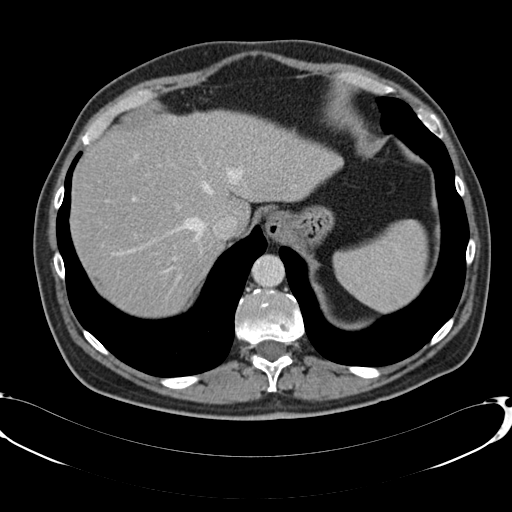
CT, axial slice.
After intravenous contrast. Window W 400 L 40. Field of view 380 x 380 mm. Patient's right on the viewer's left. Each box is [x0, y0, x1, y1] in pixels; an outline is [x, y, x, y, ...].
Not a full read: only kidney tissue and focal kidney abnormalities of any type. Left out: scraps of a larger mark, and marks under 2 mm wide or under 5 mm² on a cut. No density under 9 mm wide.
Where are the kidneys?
The slice lies above the level of the kidneys, by less than 3 cm; no kidney tissue is cut.
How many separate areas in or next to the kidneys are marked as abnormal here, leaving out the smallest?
None.